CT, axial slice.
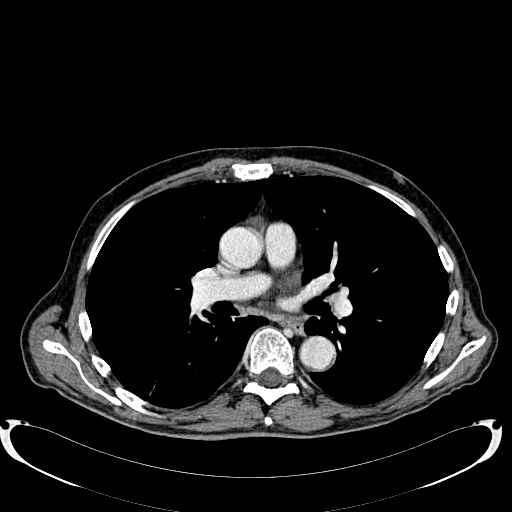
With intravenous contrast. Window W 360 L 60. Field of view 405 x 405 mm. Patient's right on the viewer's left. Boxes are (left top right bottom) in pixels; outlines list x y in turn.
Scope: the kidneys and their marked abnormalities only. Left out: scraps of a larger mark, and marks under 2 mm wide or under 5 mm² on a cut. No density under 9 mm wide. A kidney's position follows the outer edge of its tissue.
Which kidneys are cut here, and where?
The slice lies above the level of the kidney, by about 16 cm; no kidney tissue is cut.
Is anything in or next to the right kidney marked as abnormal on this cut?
No.
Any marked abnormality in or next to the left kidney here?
No.